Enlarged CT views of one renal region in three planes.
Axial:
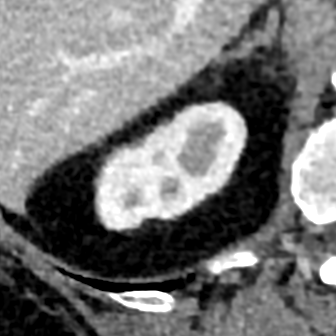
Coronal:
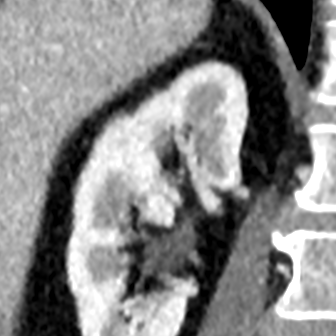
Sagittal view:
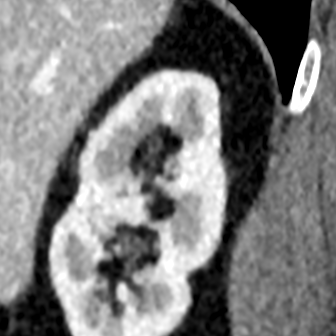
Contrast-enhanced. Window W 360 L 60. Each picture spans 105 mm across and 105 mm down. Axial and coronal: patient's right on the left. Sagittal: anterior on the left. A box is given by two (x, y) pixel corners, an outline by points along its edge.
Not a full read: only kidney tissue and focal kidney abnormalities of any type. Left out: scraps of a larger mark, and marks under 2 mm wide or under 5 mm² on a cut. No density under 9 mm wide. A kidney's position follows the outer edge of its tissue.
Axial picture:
Right kidney tissue: (96, 99)-(251, 233), cut through its upper pole.
No abnormality is recorded in the right kidney on this cut.
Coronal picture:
Right kidney (62, 61)-(251, 335) (partly outside the picture).
No focal abnormality is marked in the right kidney on this image.
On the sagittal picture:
Right kidney tissue: (46, 64)-(230, 335).
The right kidney shows no marked abnormality here.